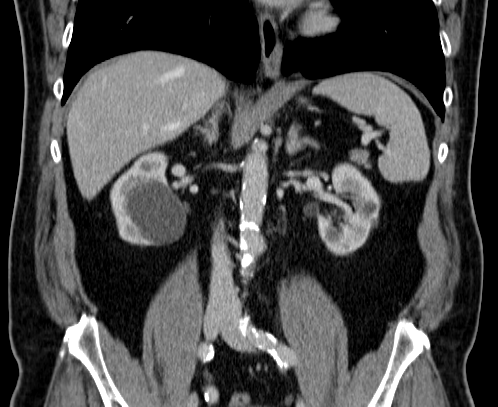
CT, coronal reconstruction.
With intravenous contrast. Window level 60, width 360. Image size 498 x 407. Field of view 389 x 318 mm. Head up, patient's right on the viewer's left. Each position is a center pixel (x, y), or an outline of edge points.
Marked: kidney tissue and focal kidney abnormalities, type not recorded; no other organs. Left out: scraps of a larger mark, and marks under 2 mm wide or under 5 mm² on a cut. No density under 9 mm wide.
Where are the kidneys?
Right kidney tissue: outline (152, 153) (160, 153) (163, 154) (165, 157) (165, 172) (168, 185) (161, 182) (153, 181) (143, 188) (135, 188) (126, 196) (129, 218) (138, 226) (144, 236) (155, 245) (137, 246) (122, 238) (118, 230) (118, 224) (112, 207) (112, 188) (118, 179) (124, 173) (126, 173) (128, 169) (139, 158). Left kidney tissue: outline (341, 165) (349, 165) (361, 172) (372, 185) (379, 197) (378, 217) (377, 219) (373, 219) (371, 221) (372, 230) (369, 234) (366, 243) (357, 251) (345, 256) (336, 255) (327, 248) (321, 238) (318, 227) (320, 217) (330, 221) (337, 228) (340, 228) (353, 213) (354, 204) (351, 196) (346, 195) (339, 197) (336, 195) (332, 187) (332, 175) (335, 169).
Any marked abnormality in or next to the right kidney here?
Yes. The right kidney has a lesion of 54 by 43 mm, medial part, outline (152, 181) (162, 182) (178, 196) (187, 218) (183, 235) (171, 244) (157, 245) (152, 243) (144, 237) (138, 227) (129, 219) (128, 216) (126, 195) (134, 188) (142, 188); mean about 10 HU, near water density, lower than the kidney tissue beside it (about 95 HU). Right renal lesion, at center (145, 166); seen only at its margin on this cut.
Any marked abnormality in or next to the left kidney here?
Yes. The left kidney has a lesion of 9 by 7 mm, medial lower pole, at center (332, 236). The left kidney has a lesion of 14 by 12 mm, mid portion, at center (369, 208); average density 15 HU, hypodense to the adjacent parenchyma (110 HU). The left kidney has a lesion of 8 by 6 mm, lateral part, at center (375, 223).